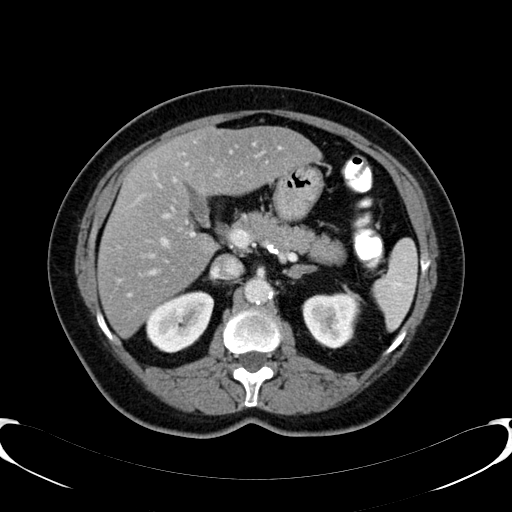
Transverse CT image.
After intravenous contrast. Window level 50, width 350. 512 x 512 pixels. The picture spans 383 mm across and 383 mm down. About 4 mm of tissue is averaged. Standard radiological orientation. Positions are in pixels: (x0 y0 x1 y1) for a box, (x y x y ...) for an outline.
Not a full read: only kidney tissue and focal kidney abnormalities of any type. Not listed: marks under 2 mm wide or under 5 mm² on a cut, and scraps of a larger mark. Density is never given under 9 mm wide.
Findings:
Right kidney tissue: (144 290 216 355); the slice crosses its upper third. Left kidney (301 292 360 350), at the level of its upper third.
No abnormality is recorded in either kidney on this cut.